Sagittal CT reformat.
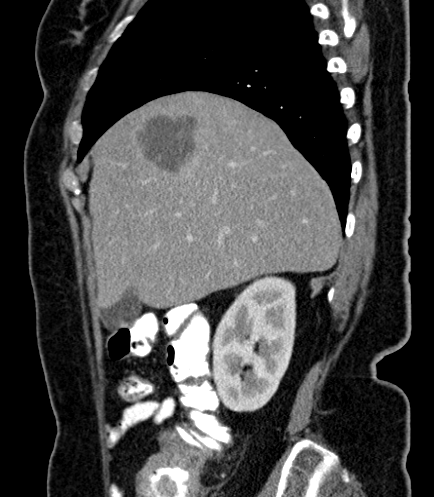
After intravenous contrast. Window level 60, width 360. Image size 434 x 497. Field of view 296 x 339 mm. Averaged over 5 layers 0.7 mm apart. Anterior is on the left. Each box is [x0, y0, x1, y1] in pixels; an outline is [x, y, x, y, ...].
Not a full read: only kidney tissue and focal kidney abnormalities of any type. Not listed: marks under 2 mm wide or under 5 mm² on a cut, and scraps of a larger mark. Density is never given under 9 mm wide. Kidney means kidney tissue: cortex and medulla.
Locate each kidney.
Right kidney tissue: [211, 275, 297, 415].
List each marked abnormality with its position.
The right kidney shows no marked lesion here.